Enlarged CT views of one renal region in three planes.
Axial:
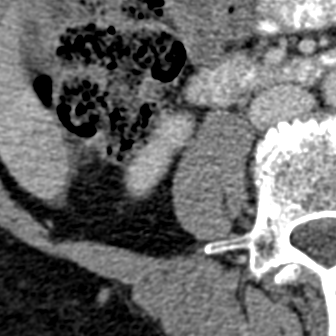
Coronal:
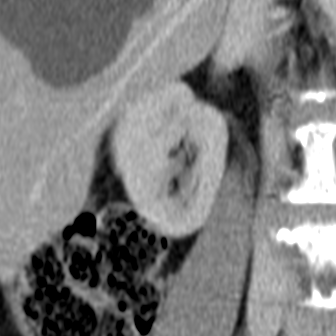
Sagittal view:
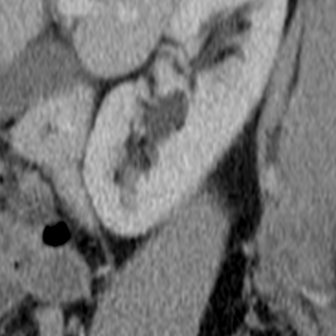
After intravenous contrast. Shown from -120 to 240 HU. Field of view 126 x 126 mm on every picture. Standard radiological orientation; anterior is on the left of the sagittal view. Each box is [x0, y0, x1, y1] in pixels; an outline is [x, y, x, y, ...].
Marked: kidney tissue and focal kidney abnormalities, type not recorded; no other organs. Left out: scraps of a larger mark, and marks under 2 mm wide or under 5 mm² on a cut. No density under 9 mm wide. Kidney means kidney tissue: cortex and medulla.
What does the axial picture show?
Right kidney [124, 113, 197, 196], at the level of its lower pole.
The right kidney shows no marked abnormality here.
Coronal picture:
Right kidney [110, 77, 231, 241].
No abnormality is recorded in the right kidney on this cut.
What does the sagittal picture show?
Right kidney tissue: in two parts, outline [185, 0, 287, 0, 287, 4, 283, 16, 283, 24, 280, 29, 276, 50, 267, 74, 267, 79, 251, 113, 240, 128, 230, 138, 221, 153, 210, 164, 200, 181, 189, 192, 188, 196, 183, 201, 176, 204, 161, 221, 143, 230, 135, 236, 128, 237, 109, 229, 105, 221, 99, 215, 85, 182, 85, 159, 89, 138, 98, 121, 101, 108, 107, 96, 113, 87, 120, 86, 125, 83, 129, 83, 137, 88, 135, 93, 140, 103, 140, 112, 137, 121, 129, 125, 128, 138, 125, 145, 127, 152, 126, 157, 123, 165, 118, 168, 115, 173, 116, 179, 122, 185, 126, 185, 129, 182, 142, 177, 156, 163, 158, 147, 170, 135, 178, 134, 183, 129, 195, 103, 197, 96, 197, 83, 208, 75, 207, 72, 220, 66, 227, 56, 240, 48, 239, 40, 249, 27, 249, 25, 243, 18, 243, 12, 236, 10, 220, 12, 219, 16, 213, 17, 209, 21, 205, 28, 207, 33, 200, 42, 181, 43, 177, 41, 171, 33, 174, 25, 173, 19, 180, 12] and [154, 54, 177, 88] (cut off by the picture's edge).
The right kidney shows no marked abnormality here.